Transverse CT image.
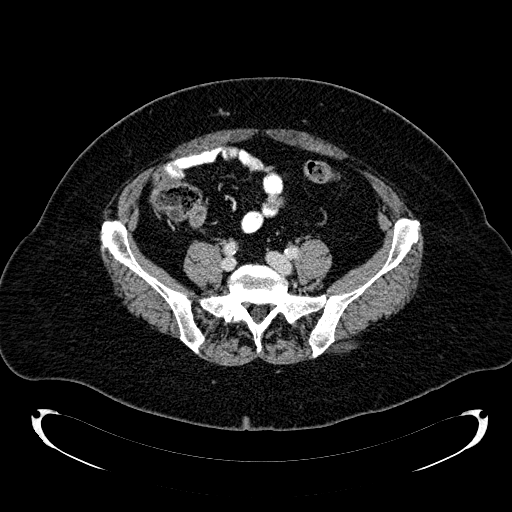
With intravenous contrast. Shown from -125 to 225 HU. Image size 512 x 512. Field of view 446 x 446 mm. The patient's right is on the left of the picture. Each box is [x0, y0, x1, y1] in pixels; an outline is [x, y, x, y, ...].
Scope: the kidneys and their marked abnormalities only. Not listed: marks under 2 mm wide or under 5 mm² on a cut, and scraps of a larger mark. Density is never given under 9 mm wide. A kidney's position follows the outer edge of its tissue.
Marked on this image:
No kidney is on this slice, which lies roughly 5 cm below the level of the kidneys.